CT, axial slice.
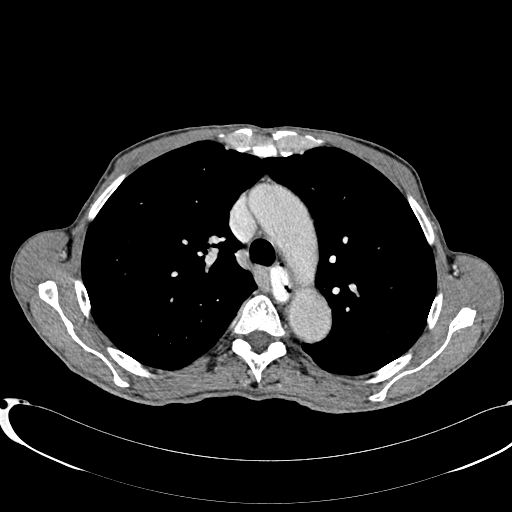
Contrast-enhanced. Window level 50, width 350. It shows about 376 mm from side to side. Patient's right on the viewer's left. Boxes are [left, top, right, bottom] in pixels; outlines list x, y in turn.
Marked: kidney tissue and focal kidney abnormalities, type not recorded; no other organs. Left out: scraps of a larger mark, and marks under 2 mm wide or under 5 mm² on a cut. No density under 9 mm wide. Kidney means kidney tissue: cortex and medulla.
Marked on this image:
The slice lies above the level of the kidneys, by about 17 cm; no kidney tissue is cut.